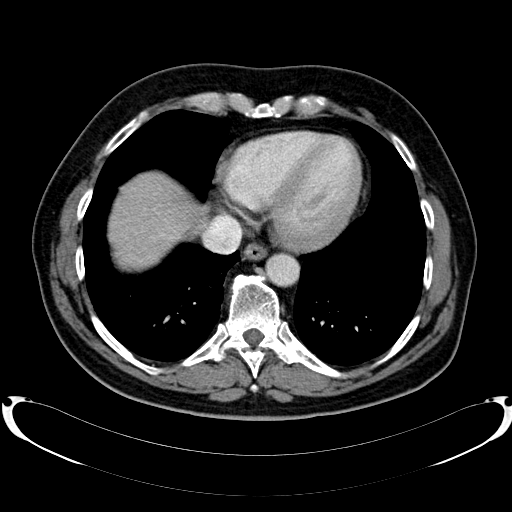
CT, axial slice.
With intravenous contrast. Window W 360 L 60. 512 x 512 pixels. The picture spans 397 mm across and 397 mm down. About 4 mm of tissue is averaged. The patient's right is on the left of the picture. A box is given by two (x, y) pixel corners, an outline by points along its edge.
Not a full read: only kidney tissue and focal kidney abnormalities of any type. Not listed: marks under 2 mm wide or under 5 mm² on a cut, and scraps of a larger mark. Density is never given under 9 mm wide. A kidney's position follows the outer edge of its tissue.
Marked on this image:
The slice lies above the level of the kidneys, by about 8 cm; no kidney tissue is cut.